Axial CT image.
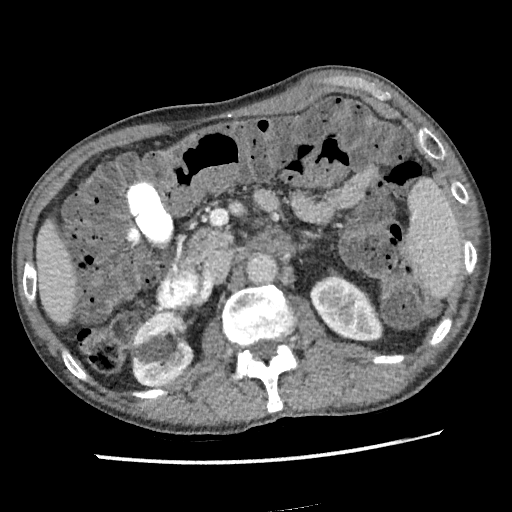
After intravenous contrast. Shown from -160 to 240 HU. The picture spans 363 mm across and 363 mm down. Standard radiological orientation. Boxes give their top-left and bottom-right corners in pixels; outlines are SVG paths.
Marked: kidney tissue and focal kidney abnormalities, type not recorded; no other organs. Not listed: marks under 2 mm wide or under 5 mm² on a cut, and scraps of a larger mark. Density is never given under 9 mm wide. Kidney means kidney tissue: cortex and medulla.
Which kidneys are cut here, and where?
Right kidney tissue: in two parts, outline M159 313L175 314L182 321L183 327L182 329L177 334L174 335L171 334L168 337L167 335L162 334L152 336L149 340L132 347V342L139 330L146 322L153 317L157 316Z and outline M178 340L184 341L190 347L192 359L188 366L177 377L164 385H142L137 375L136 373L135 375L133 374L132 356H135L140 362L144 364L159 362L161 366L165 365L170 359L172 349L174 345L177 344Z. Left kidney tissue: outline M330 276H337L338 278L350 282L352 285L360 289L367 296V298L370 300L375 314L378 317L379 322L381 323L382 331L381 337L379 339L370 341L348 339L347 337L340 336L338 333L330 329L329 325L324 322L323 318L319 315L315 306L313 305V300L310 297V293L317 282H321L323 279L329 278Z; the slice crosses its upper pole.
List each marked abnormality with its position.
The right kidney has a focal lesion of 29 x 22 mm, at x1=131 y1=333 x2=173 y2=367; about 20 HU inside, lower than the kidney tissue beside it (about 140 HU).
The left kidney shows no marked focal lesion here.